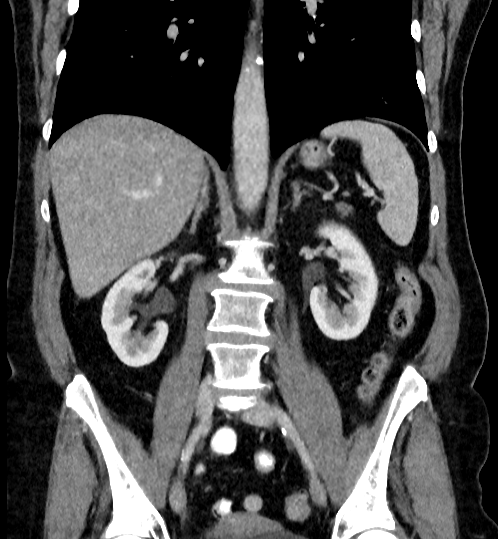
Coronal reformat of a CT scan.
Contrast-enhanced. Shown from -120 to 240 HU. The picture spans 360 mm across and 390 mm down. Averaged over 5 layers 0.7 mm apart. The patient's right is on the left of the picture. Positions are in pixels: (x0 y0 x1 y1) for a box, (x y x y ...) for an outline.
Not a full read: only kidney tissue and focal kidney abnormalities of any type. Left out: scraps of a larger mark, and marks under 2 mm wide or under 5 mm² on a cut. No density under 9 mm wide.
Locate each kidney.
The right renal parenchyma is at (99 259 169 369). Left kidney tissue: (308 224 380 342).
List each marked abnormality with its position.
No focal abnormality is marked in either kidney on this image.